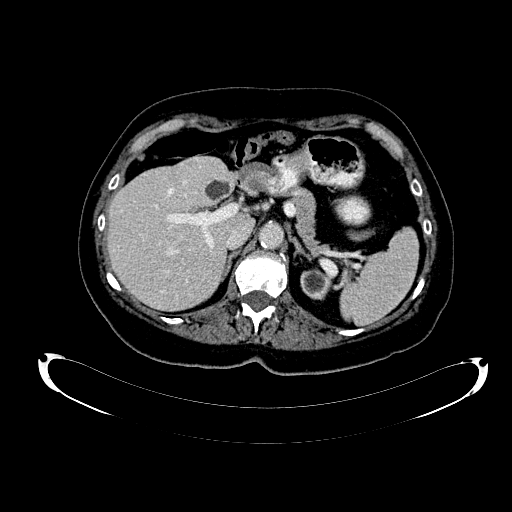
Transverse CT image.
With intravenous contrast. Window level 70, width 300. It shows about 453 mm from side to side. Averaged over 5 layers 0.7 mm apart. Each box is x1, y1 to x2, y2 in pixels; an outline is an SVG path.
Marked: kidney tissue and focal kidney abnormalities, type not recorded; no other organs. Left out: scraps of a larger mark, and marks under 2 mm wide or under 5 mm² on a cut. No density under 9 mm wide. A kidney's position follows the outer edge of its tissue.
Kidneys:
No right kidney on this image. Left kidney x1=298 y1=269 x2=332 y2=301, at the level of its upper third.
The left kidney shows no marked focal lesion here.